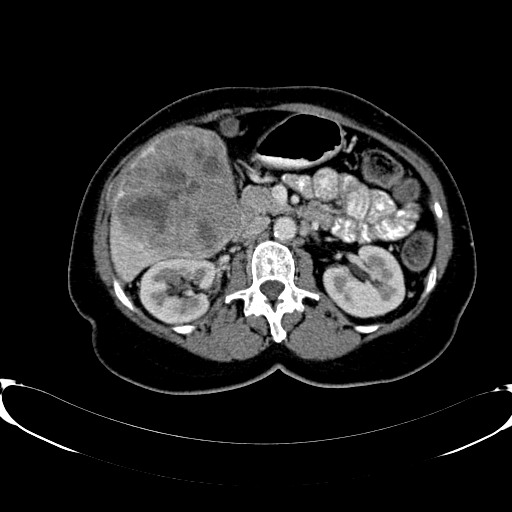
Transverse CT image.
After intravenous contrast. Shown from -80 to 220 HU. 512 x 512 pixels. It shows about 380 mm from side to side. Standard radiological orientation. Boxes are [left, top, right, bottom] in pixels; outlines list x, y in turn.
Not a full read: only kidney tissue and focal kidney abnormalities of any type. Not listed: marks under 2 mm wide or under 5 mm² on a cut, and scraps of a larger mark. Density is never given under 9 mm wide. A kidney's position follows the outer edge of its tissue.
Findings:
Right kidney [138, 256, 220, 326], at the level of its interpolar region. Left kidney tissue: [321, 243, 408, 320], cut through its interpolar region.
No focal abnormality is marked in either kidney on this image.